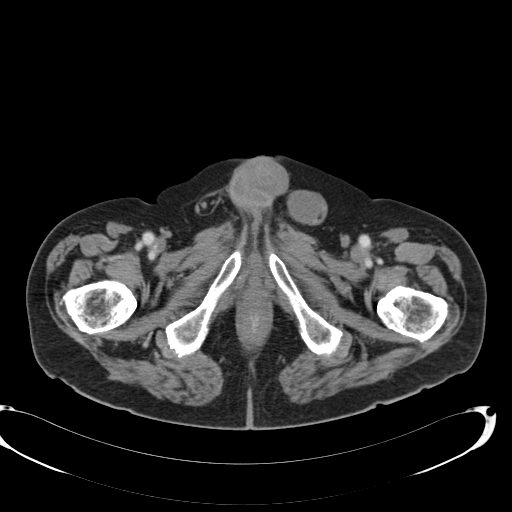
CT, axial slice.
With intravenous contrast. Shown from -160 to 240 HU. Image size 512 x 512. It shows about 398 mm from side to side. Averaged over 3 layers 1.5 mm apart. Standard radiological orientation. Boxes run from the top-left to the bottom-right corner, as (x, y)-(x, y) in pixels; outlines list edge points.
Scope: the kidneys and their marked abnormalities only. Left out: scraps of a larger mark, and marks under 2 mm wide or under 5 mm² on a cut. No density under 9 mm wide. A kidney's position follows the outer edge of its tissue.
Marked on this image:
The slice lies below the level of the kidneys, by roughly 24 cm; no kidney tissue is cut.